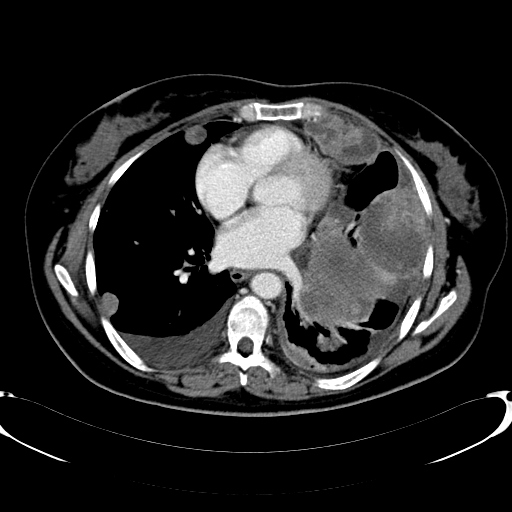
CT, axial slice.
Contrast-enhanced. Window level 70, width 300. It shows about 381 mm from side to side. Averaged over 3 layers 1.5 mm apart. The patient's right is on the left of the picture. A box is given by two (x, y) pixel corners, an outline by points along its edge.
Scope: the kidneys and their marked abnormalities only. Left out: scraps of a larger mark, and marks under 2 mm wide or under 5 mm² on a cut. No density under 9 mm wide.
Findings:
This slice is roughly 9 cm above the level of the kidneys and shows no kidney.